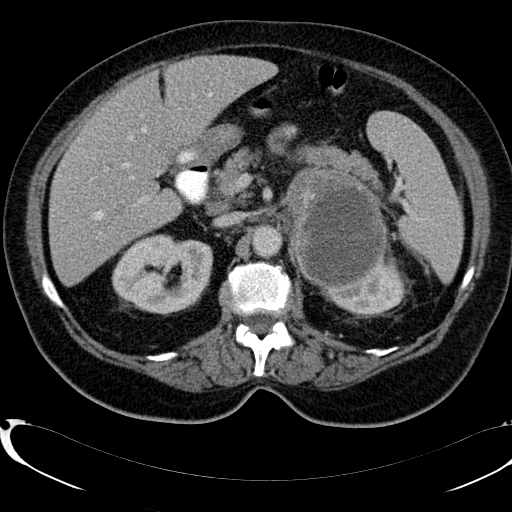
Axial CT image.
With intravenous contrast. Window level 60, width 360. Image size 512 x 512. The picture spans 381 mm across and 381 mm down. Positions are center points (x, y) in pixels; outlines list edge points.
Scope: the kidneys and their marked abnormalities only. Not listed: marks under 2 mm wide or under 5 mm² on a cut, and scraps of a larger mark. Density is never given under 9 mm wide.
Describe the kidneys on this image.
Right kidney tissue: outline (156, 235) (167, 235) (168, 237) (171, 237) (173, 241) (176, 242) (202, 242) (205, 245) (210, 246) (212, 251) (212, 270) (210, 281) (208, 282) (206, 288) (200, 295) (199, 300) (195, 304) (190, 305) (187, 308) (167, 314) (149, 312) (148, 310) (138, 308) (133, 302) (126, 301) (124, 298) (122, 298) (116, 292) (113, 285) (114, 269) (116, 268) (118, 262) (124, 256) (126, 251) (136, 243) (143, 241) (146, 238) (155, 237). Left kidney tissue: outline (378, 262) (384, 263) (385, 265) (390, 266) (393, 270) (395, 270) (400, 280) (402, 281) (404, 290) (403, 300) (400, 302) (398, 306) (382, 314) (363, 316) (362, 314) (355, 314) (349, 312) (348, 310) (336, 305) (331, 300) (331, 295) (328, 293) (328, 289) (338, 288) (348, 283) (365, 278) (371, 272) (374, 265).
9.2 x 7.4 cm mass next to the left kidney, outline (318, 168) (329, 168) (345, 174) (353, 178) (369, 190) (377, 202) (385, 232) (383, 253) (379, 261) (374, 266) (371, 273) (366, 278) (349, 283) (339, 288) (328, 288) (316, 284) (304, 274) (295, 258) (294, 235) (297, 227) (297, 220) (295, 212) (289, 200) (288, 190) (292, 180) (300, 172) (307, 169); more likely adrenal than renal; mean about 30 HU, hypodense to the adjacent parenchyma (95 HU).